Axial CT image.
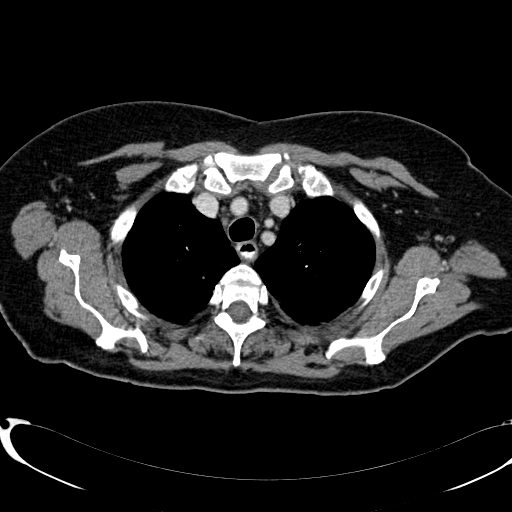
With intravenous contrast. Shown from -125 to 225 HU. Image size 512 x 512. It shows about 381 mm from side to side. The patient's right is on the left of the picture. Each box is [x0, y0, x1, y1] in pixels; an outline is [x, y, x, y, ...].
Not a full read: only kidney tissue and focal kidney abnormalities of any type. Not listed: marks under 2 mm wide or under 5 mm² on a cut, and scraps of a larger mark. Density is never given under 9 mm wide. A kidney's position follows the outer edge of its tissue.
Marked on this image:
The slice lies above the level of the kidneys, by roughly 21 cm; no kidney tissue is cut.